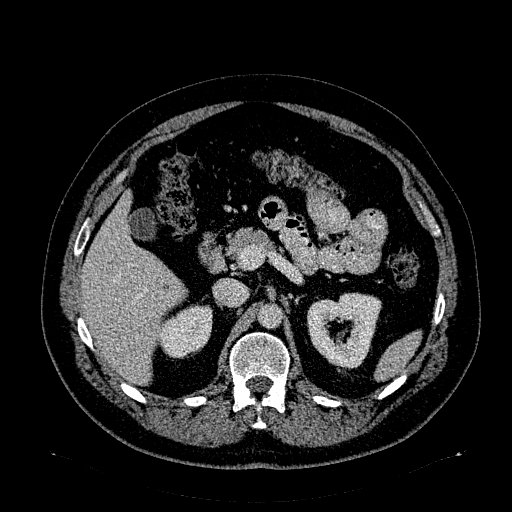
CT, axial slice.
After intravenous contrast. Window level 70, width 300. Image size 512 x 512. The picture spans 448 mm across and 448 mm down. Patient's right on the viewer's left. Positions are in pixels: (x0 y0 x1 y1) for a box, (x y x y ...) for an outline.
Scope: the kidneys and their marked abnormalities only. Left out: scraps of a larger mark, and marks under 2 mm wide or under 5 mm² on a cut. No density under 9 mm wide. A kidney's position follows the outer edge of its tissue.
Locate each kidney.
Right kidney tissue: outline (197 306 209 307 211 310 211 319 213 320 213 323 211 324 211 331 208 341 200 349 188 352 184 355 178 355 177 357 174 357 173 355 168 354 162 345 163 326 168 320 175 318 179 313 188 310 191 307); the slice crosses its upper third. Left kidney tissue: outline (345 294 365 295 380 301 380 309 376 322 373 326 365 361 358 367 354 368 346 368 334 365 324 355 322 355 313 345 309 331 309 325 307 322 308 311 310 310 310 307 313 304 320 301 333 301 337 303 339 301 339 298).
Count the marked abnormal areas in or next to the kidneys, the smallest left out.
None.
No focal lesion is recorded in either kidney on this cut.